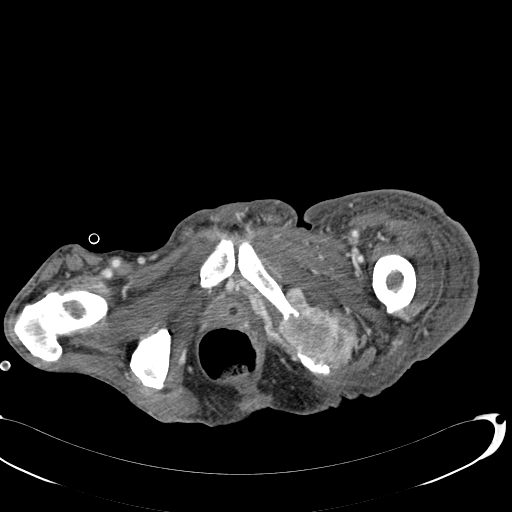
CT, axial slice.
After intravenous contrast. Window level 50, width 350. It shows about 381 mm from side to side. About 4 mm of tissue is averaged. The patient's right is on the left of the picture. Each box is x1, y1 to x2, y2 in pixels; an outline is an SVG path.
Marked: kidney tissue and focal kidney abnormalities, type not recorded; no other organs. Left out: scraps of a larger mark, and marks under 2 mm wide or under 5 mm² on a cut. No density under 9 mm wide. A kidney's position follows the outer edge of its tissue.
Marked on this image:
The slice lies below the level of the kidney, by roughly 16 cm; no kidney tissue is cut.